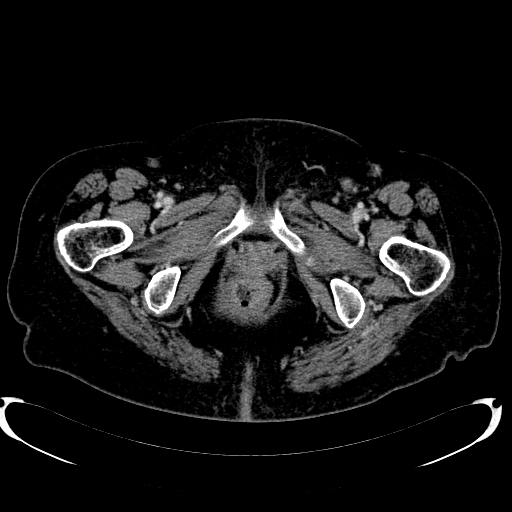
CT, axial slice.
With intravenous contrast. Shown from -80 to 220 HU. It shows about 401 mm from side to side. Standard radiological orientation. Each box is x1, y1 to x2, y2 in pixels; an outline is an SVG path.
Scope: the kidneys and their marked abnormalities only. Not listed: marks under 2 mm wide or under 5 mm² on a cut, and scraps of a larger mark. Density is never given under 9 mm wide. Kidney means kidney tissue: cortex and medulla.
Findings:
No kidney is on this slice, which lies roughly 17 cm below the level of the kidneys.